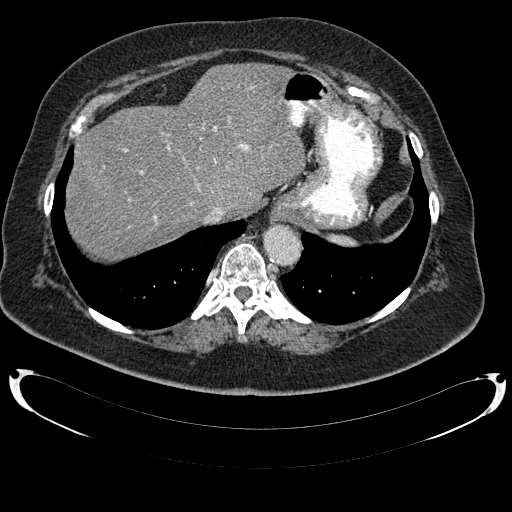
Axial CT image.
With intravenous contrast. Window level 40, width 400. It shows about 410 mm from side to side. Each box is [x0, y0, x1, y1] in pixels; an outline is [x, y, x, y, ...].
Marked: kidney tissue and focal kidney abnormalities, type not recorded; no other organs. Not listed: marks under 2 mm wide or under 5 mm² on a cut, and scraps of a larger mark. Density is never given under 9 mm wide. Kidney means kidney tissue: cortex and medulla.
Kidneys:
The slice lies above the level of the kidney, by about 7 cm; no kidney tissue is cut.